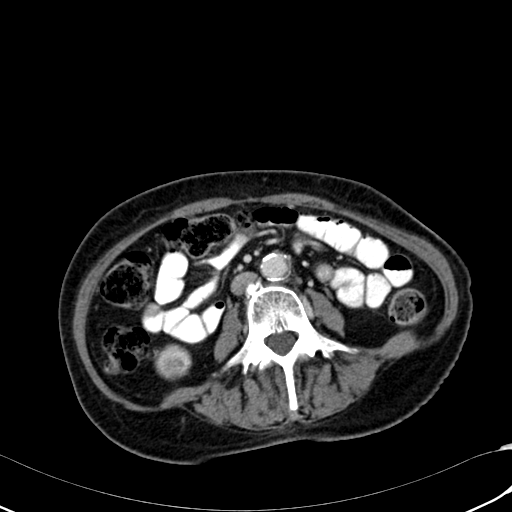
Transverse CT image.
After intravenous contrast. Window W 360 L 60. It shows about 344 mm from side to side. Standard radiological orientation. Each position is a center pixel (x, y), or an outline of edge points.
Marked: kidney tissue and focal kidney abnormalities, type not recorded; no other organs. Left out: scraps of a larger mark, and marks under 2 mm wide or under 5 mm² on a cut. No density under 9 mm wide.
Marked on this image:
Right kidney tissue: outline (170, 348) (182, 349) (185, 350) (189, 354) (188, 369) (179, 376) (178, 374) (177, 375) (170, 375) (169, 375) (170, 377) (167, 377) (163, 375) (158, 369) (158, 359) (159, 357) (164, 351); the slice crosses its lower pole. The left kidney is not seen on this cut.
| Finding | Site and notes | Size | Density | Location |
|---|---|---|---|---|
| lesion, right kidney | seen only at its margin on this cut | - | - | center (180, 363) |